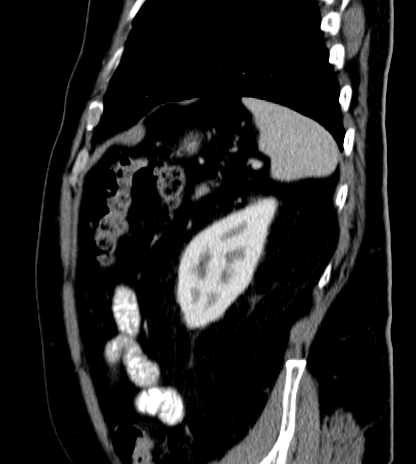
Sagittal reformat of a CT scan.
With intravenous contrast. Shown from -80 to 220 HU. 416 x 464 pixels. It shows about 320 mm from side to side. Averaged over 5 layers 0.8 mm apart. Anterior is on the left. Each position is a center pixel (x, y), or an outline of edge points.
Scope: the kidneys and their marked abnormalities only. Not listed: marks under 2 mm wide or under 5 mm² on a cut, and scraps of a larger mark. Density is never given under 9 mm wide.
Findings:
Left kidney tissue: outline (267, 198) (274, 199) (276, 204) (275, 215) (269, 224) (269, 234) (264, 241) (263, 249) (257, 258) (255, 268) (249, 284) (230, 303) (227, 309) (218, 320) (213, 320) (201, 328) (189, 327) (184, 319) (179, 299) (179, 270) (182, 259) (187, 250) (187, 246) (195, 236) (213, 224) (235, 212) (243, 210).
No abnormality is recorded in the left kidney on this cut.